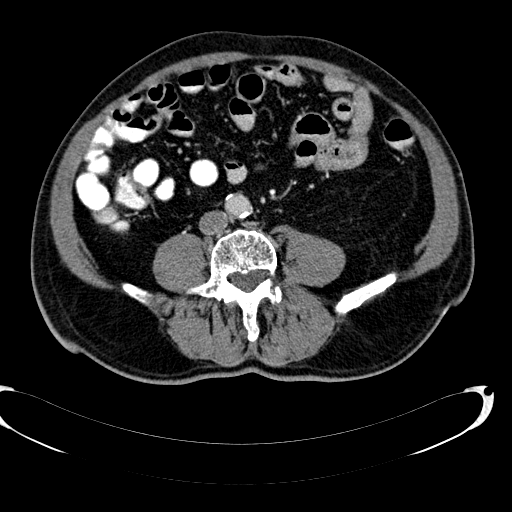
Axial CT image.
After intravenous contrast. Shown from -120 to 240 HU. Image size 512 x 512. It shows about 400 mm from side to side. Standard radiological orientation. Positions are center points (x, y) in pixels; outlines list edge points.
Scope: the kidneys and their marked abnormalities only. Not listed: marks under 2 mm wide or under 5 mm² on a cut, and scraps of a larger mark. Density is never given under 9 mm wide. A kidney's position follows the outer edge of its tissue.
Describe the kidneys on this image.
This slice is less than 3 cm below the level of the kidney and shows no kidney.